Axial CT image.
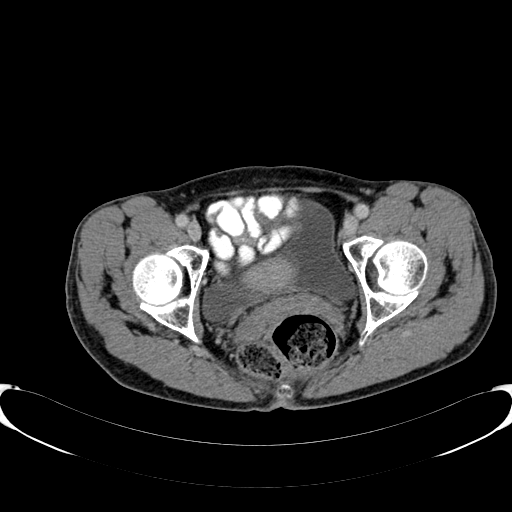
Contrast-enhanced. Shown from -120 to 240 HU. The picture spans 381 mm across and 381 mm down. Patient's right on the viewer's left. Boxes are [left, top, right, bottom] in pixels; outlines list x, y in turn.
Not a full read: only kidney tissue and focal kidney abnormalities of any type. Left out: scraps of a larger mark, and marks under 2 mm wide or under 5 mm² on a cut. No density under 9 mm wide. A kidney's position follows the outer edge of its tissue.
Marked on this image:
This slice is roughly 12 cm below the level of the kidneys and shows no kidney.